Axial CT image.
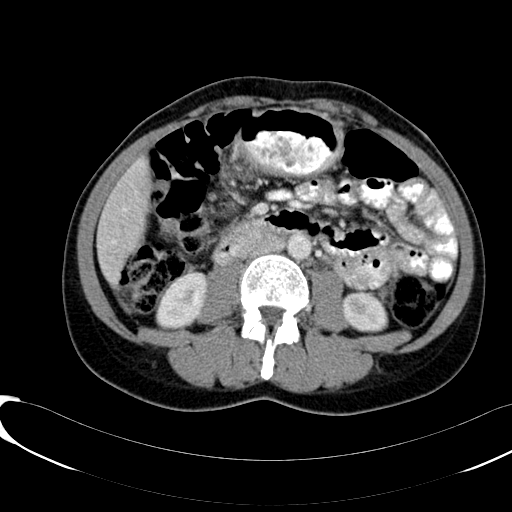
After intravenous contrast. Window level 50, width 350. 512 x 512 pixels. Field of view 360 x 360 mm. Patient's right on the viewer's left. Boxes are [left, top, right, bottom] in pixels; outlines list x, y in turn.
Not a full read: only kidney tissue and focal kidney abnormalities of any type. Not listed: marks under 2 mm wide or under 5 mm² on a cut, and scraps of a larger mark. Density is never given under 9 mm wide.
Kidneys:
Right kidney [155, 270, 208, 331]; the slice crosses its lower third. The left renal parenchyma is at [342, 291, 390, 333]; the slice crosses its lower third.
No lesion is recorded in either kidney on this cut.